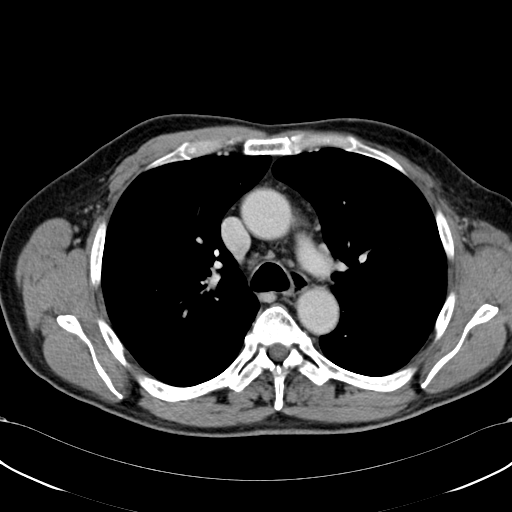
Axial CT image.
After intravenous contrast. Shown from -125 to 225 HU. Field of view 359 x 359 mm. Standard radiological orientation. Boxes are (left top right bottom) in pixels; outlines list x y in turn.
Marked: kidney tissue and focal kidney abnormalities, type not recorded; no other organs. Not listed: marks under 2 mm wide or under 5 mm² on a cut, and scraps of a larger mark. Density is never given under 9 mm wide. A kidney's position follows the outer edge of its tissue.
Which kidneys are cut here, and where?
No kidney is on this slice, which lies about 19 cm above the level of the kidneys.
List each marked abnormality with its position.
None.